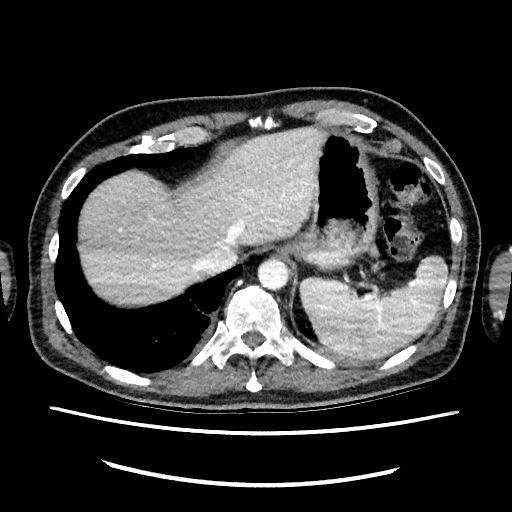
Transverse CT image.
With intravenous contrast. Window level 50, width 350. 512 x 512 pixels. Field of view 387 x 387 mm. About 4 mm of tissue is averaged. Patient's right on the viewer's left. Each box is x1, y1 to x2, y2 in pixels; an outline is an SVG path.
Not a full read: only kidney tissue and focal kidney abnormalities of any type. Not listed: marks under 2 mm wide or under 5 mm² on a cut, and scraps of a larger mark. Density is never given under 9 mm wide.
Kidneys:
No kidney is on this slice, which lies roughly 4 cm above the level of the kidney.